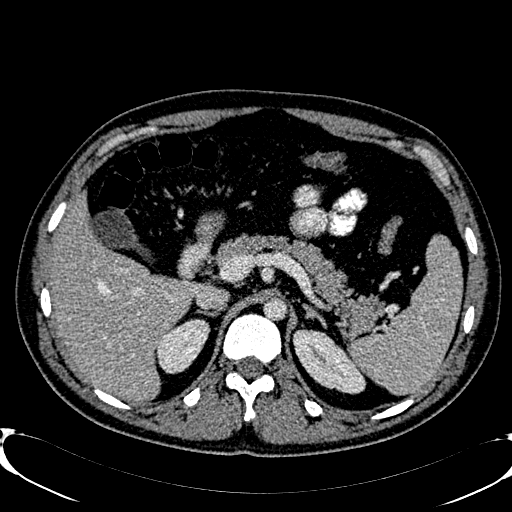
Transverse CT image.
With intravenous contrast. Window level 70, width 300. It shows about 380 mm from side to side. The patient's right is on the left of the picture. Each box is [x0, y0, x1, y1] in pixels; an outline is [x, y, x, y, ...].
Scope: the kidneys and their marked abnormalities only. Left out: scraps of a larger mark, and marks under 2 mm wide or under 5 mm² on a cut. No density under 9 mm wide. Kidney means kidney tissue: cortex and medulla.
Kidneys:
Right kidney tissue: [157, 317, 212, 375], cut through its upper pole. Left kidney [291, 329, 366, 396]; the slice crosses its upper pole.
No focal abnormality is marked in either kidney on this image.